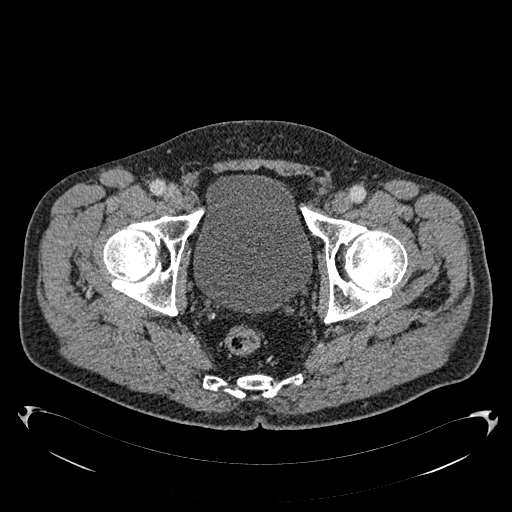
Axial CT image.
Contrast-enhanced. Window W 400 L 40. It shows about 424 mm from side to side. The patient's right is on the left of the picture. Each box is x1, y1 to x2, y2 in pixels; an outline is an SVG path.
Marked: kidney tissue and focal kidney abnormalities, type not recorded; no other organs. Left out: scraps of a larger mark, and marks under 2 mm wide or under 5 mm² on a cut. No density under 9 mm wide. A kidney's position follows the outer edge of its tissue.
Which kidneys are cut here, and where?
This slice is about 17 cm below the level of the kidney and shows no kidney.
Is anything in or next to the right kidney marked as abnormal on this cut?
No.
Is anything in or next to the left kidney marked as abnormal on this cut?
No.